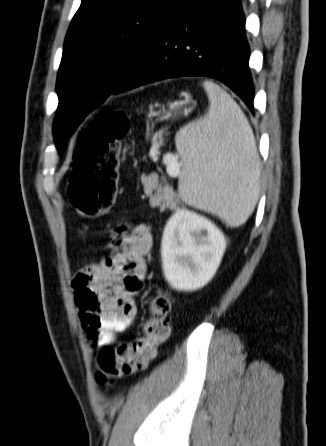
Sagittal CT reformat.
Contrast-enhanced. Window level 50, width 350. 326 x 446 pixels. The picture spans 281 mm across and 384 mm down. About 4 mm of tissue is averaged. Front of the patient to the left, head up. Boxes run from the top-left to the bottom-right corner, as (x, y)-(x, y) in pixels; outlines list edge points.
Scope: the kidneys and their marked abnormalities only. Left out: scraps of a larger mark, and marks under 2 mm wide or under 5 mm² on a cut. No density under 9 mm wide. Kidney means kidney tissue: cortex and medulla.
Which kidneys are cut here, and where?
Left kidney tissue: (159, 207)-(229, 293).
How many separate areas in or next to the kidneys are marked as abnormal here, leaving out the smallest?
One.
- 0.6 x 0.5 cm focal lesion of the left kidney, posterior part, at (200, 228)-(209, 236).